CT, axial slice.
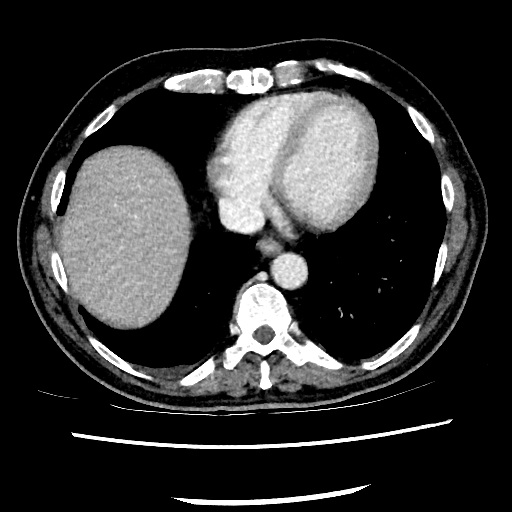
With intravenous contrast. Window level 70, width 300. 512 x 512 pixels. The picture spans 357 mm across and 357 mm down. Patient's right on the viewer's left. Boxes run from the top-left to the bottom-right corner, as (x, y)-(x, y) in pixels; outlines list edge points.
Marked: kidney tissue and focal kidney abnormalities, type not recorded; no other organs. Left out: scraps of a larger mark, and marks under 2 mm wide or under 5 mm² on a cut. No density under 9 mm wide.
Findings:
This slice is about 6 cm above the level of the kidneys and shows no kidney.